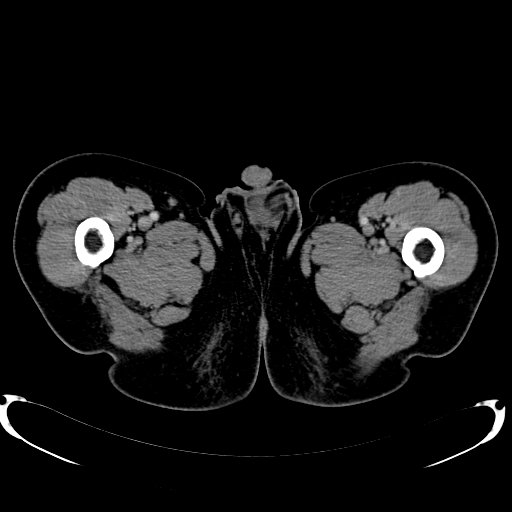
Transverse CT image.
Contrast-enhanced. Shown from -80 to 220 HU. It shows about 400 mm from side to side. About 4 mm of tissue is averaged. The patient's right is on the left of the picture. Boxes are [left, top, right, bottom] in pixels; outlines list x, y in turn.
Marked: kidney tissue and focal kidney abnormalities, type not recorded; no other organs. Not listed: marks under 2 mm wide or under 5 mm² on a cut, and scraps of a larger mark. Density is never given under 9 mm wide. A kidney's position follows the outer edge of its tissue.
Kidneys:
The slice lies below the level of the kidneys, by roughly 27 cm; no kidney tissue is cut.